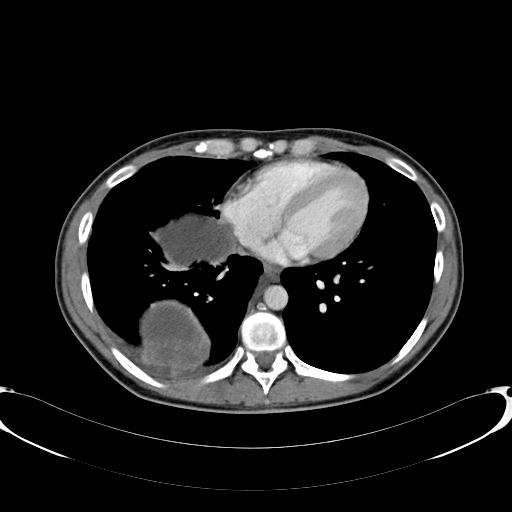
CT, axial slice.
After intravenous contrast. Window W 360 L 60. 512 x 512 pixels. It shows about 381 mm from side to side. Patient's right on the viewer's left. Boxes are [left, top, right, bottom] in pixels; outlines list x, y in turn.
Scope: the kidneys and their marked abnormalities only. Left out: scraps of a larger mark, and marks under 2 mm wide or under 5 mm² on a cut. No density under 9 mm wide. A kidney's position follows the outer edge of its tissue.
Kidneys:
This slice is roughly 7 cm above the level of the kidneys and shows no kidney.